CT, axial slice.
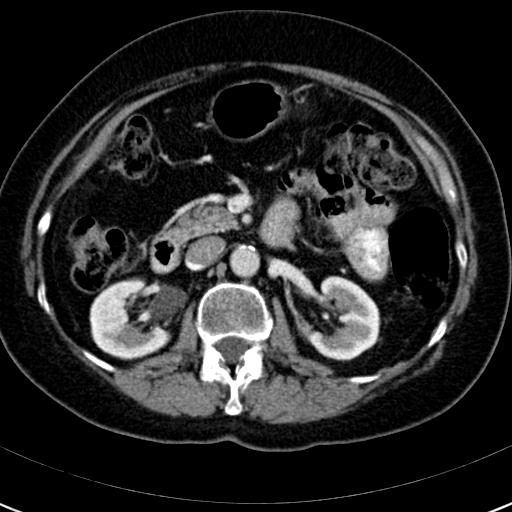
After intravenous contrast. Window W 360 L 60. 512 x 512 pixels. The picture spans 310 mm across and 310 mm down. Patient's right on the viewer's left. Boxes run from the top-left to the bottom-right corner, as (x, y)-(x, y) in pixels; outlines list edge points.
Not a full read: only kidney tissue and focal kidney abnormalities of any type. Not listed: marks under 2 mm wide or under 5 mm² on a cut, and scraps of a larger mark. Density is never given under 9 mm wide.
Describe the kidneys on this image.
Right kidney tissue: outline (124, 281) (142, 281) (145, 285) (137, 292) (128, 296) (126, 299) (125, 310) (128, 312) (128, 324) (132, 328) (140, 332) (150, 334) (151, 336) (153, 332) (158, 330) (165, 331) (169, 334) (169, 341) (166, 344) (164, 344) (150, 354) (147, 354) (140, 358) (124, 359) (120, 356) (114, 356) (102, 350) (93, 338) (91, 329) (90, 317) (92, 304) (94, 304) (96, 299) (103, 292) (110, 289) (114, 285), cut through its interpolar region. Left kidney tissue: outline (330, 276) (340, 276) (346, 280) (351, 281) (357, 287) (362, 288) (366, 294) (374, 300) (375, 306) (379, 309) (378, 341) (376, 340) (366, 350) (363, 351) (360, 355) (351, 360) (339, 360) (329, 358) (322, 354) (313, 344) (307, 341) (299, 332) (299, 322) (304, 322) (309, 325) (314, 332) (320, 332) (328, 340) (332, 339) (336, 331) (343, 327) (343, 324) (339, 320) (341, 317) (338, 309) (339, 308) (336, 306) (337, 302) (333, 298) (326, 296) (321, 288) (323, 282) (327, 280) (327, 278) (329, 278); the slice crosses its interpolar region.
No lesion is recorded in either kidney on this cut.